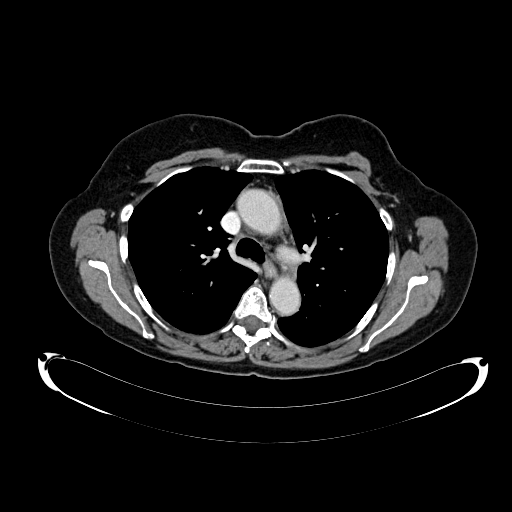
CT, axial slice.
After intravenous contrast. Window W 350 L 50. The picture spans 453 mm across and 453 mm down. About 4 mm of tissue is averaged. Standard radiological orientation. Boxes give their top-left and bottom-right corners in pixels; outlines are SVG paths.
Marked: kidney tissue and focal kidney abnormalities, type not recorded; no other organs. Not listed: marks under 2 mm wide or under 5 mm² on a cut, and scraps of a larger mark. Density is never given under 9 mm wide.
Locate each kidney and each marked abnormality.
This slice is about 18 cm above the level of the kidneys and shows no kidney.